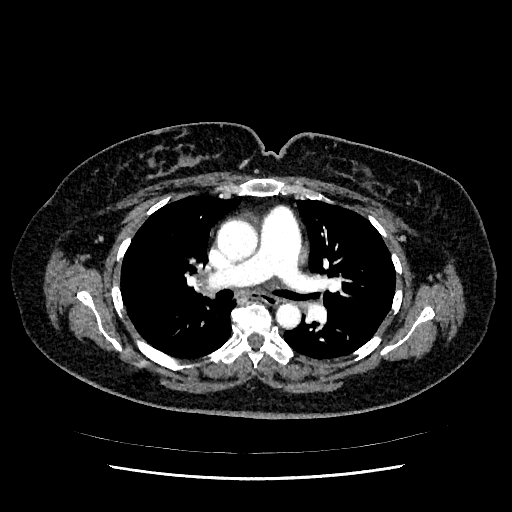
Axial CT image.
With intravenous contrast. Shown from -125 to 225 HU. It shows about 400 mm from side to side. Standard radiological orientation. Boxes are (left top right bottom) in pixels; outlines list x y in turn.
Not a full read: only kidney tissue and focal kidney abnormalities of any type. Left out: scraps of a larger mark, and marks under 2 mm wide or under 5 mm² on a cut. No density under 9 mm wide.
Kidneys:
The slice lies above the level of the kidneys, by about 14 cm; no kidney tissue is cut.